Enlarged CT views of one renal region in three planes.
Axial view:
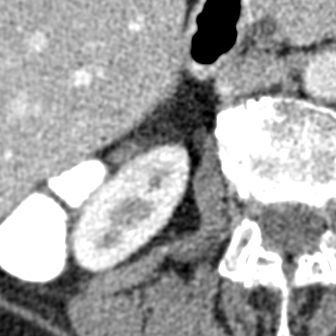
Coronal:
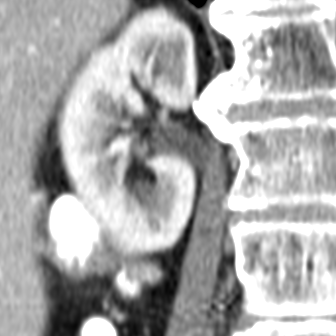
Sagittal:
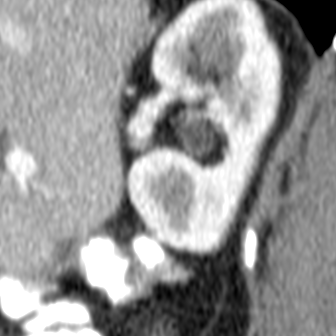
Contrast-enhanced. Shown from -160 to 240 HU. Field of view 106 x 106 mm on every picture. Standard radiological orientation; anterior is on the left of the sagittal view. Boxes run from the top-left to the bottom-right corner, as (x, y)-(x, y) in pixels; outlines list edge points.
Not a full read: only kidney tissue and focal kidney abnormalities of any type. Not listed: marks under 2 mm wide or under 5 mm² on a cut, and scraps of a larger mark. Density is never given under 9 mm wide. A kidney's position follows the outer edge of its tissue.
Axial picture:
Right kidney tissue: (67, 138)-(193, 274); the slice crosses its lower pole.
No focal abnormality is marked in the right kidney on this image.
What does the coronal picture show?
Right kidney (56, 8)-(201, 257).
No focal abnormality is marked in the right kidney on this image.
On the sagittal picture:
The right renal parenchyma is at (125, 0)-(285, 257).
The right kidney shows no marked focal abnormality here.